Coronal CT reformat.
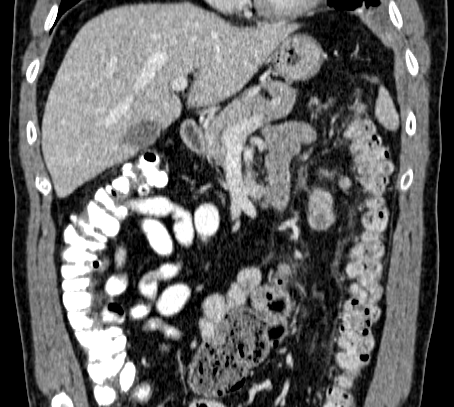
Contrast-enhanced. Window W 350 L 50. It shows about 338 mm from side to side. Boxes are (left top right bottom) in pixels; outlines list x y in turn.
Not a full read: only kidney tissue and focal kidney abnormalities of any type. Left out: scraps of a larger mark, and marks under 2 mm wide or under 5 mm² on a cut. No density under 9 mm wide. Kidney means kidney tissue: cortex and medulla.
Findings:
The right kidney is not seen on this cut. No left kidney tissue is outlined on this cut, only the abnormality.
| Finding and side | Description | Size on this cut | Attenuation | Position |
|---|---|---|---|---|
| abnormality, left kidney | - | 32 by 22 mm | attenuation near 90 HU | (306 186 338 231) |
| abnormality, left kidney | - | 10 by 9 mm | - | (337 176 352 190) |